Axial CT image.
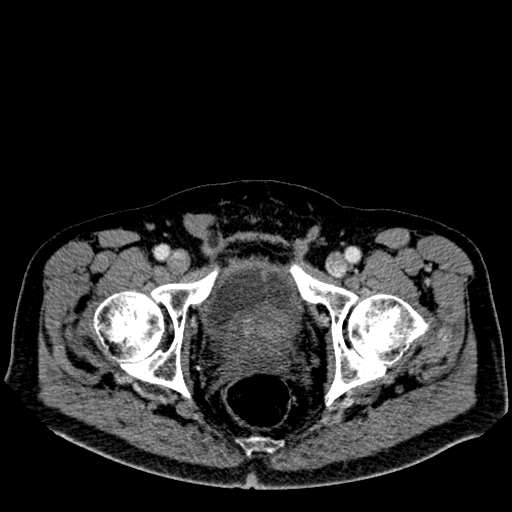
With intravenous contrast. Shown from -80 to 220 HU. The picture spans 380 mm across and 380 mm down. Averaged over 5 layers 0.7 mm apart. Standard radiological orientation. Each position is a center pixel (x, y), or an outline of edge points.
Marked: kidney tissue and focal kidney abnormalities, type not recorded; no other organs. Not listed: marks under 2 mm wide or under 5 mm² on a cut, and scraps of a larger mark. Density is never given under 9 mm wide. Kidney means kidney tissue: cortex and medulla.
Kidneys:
No kidney is on this slice, which lies about 16 cm below the level of the kidney.